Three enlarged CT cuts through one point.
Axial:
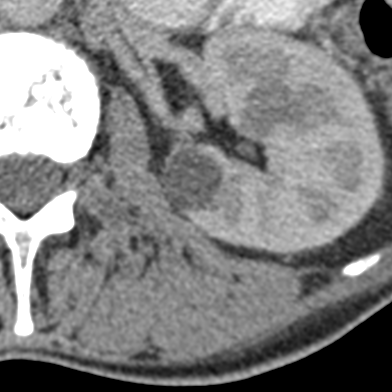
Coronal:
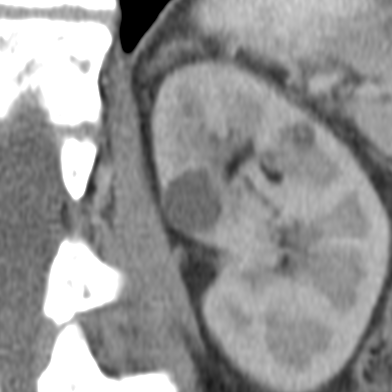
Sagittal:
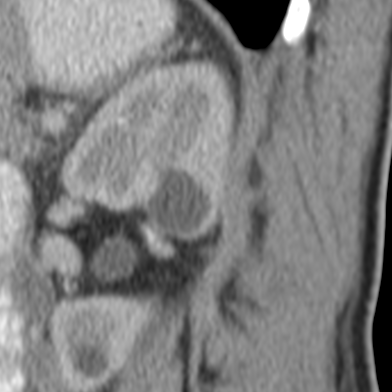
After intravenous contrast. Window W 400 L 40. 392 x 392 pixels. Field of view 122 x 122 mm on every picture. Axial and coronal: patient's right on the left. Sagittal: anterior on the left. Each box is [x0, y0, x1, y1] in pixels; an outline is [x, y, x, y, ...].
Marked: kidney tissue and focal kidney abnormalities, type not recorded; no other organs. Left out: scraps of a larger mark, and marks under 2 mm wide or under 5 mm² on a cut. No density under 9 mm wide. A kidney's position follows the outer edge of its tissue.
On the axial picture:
Left kidney tissue: outline [234, 32, 276, 32, 273, 35, 275, 36, 288, 36, 316, 48, 334, 59, 340, 66, 354, 75, 361, 89, 370, 100, 375, 114, 377, 139, 384, 148, 382, 194, 370, 209, 368, 215, 347, 234, 317, 250, 311, 252, 259, 252, 243, 245, 236, 245, 211, 238, 192, 223, 179, 216, 180, 211, 189, 207, 199, 207, 202, 209, 207, 207, 213, 201, 214, 193, 220, 185, 220, 169, 208, 157, 198, 154, 194, 148, 187, 148, 179, 152, 170, 150, 173, 139, 173, 125, 189, 107, 197, 107, 204, 116, 202, 133, 198, 138, 202, 143, 206, 145, 217, 145, 228, 156, 234, 157, 238, 161, 242, 161, 256, 168, 260, 172, 262, 172, 266, 168, 268, 158, 264, 154, 263, 146, 258, 141, 233, 132, 224, 121, 221, 122, 215, 114, 209, 113, 204, 103, 202, 94, 204, 49, 211, 39]; the slice crosses its mid portion.
- The left kidney has a focal abnormality of 2.0 x 1.9 cm, medial part, at [159, 146, 222, 213]; average density 5 HU, close to water in density, lower than the kidney tissue beside it (about 75 HU).
- 1.4 x 1.1 cm focal abnormality of the left kidney, anteromedial part, at [248, 89, 285, 136]; mean about 40 HU, darker than the nearby kidney tissue (about 75 HU).
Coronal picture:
Left kidney tissue: outline [211, 64, 231, 65, 238, 69, 249, 71, 258, 76, 270, 88, 289, 99, 308, 115, 307, 121, 287, 129, 282, 135, 283, 139, 291, 144, 300, 155, 312, 156, 315, 153, 316, 138, 313, 125, 315, 123, 327, 129, 357, 160, 386, 211, 390, 243, 381, 292, 353, 348, 353, 352, 338, 372, 331, 375, 313, 391, 277, 391, 260, 383, 246, 372, 217, 339, 201, 314, 201, 308, 206, 289, 217, 278, 219, 269, 226, 260, 227, 256, 220, 248, 201, 241, 195, 236, 199, 230, 210, 227, 216, 221, 220, 212, 219, 197, 213, 189, 208, 175, 203, 171, 185, 174, 174, 181, 167, 191, 163, 190, 160, 183, 154, 159, 152, 119, 161, 88, 168, 76, 186, 65].
- The left kidney has a focal abnormality of 2.0 x 1.9 cm, medial part, at [159, 169, 222, 237].
- The left kidney has a focal abnormality of 1.2 x 1.0 cm, lateral part, at [280, 118, 318, 159].
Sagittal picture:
Left kidney tissue: in two parts, outline [89, 296, 150, 297, 160, 302, 160, 310, 118, 371, 102, 387, 95, 391, 67, 391, 59, 377, 54, 360, 54, 352, 50, 343, 52, 312, 59, 302, 78, 301] and outline [192, 63, 212, 63, 220, 67, 228, 88, 234, 116, 232, 164, 227, 180, 224, 208, 219, 216, 218, 227, 204, 236, 190, 237, 205, 213, 207, 205, 203, 194, 195, 187, 193, 182, 187, 176, 176, 171, 169, 171, 165, 174, 158, 194, 145, 210, 112, 210, 95, 201, 79, 200, 69, 194, 68, 184, 63, 179, 65, 173, 64, 158, 82, 134, 93, 115, 125, 85, 138, 76, 148, 74, 153, 70, 162, 69, 169, 65, 187, 65].
The left kidney has a focal abnormality of 1.0 x 0.9 cm, lower pole, at [73, 344, 108, 377].
The left kidney has a focal abnormality of 2.1 x 1.9 cm, posterior part, at [146, 169, 209, 238].
Axial [159, 146, 222, 213], coronal [159, 169, 222, 237] and sagittal [146, 169, 209, 238] show the same focal abnormality: left kidney, medial part, at the junction of the mid portion and upper pole, transverse 18 mm, AP 20 mm, craniocaudal 20 mm.